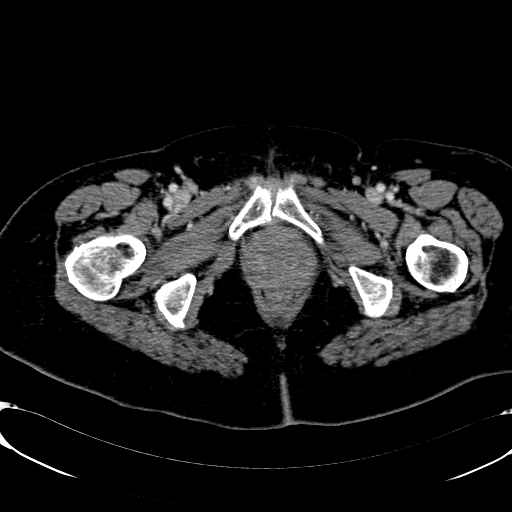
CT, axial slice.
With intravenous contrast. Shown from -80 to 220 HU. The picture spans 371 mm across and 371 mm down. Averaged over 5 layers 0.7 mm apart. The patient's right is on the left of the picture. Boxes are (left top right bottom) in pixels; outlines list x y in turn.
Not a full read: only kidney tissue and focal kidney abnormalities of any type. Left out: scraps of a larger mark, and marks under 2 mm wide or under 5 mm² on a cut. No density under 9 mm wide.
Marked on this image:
This slice is about 20 cm below the level of the kidneys and shows no kidney.